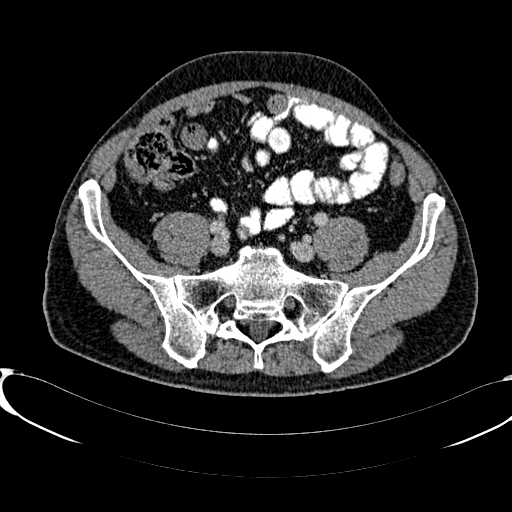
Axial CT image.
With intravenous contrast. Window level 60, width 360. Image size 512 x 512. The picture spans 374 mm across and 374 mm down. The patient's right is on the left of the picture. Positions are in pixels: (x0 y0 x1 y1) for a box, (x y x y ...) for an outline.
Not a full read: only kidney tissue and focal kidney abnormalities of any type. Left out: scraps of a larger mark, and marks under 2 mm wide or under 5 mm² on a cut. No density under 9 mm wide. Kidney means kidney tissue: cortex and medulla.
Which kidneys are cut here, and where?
This slice is roughly 8 cm below the level of the kidneys and shows no kidney.
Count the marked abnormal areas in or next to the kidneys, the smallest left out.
None.